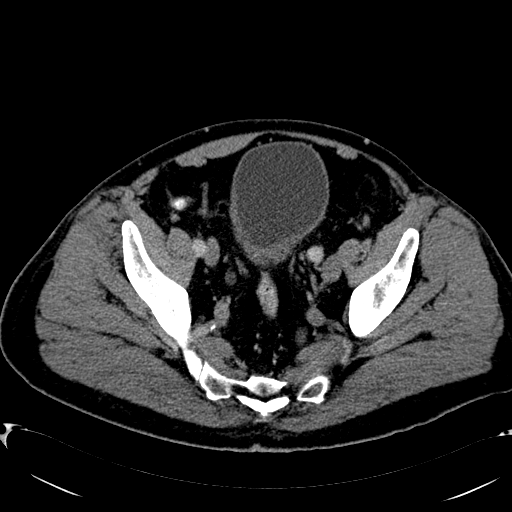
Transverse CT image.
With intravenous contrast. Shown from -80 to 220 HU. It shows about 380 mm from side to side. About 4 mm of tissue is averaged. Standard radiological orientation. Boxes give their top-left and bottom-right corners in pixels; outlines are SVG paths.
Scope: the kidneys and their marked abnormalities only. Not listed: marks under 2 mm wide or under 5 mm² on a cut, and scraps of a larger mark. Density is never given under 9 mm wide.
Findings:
No kidney is on this slice, which lies about 13 cm below the level of the kidney.